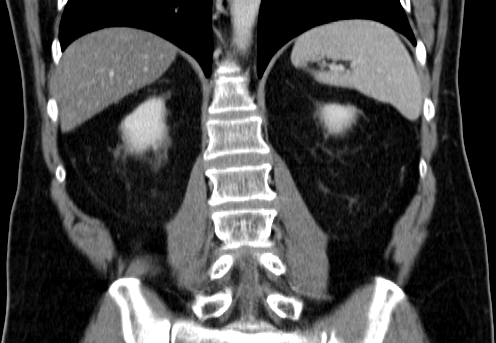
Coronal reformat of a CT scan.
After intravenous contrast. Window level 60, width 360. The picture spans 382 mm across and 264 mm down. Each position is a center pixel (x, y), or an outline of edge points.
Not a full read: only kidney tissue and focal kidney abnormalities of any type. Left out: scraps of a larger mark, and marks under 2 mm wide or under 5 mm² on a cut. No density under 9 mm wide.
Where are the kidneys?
Right kidney tissue: outline (152, 97) (161, 97) (165, 99) (165, 134) (161, 140) (153, 144) (153, 148) (144, 154) (131, 154) (130, 151) (133, 148) (133, 146) (130, 144) (129, 141) (126, 140) (122, 134) (122, 123) (129, 113) (131, 113) (136, 107) (148, 98). Left kidney tissue: outline (329, 103) (340, 104) (346, 107) (350, 107) (352, 109) (354, 113) (354, 117) (351, 121) (351, 126) (350, 127) (344, 129) (342, 132) (339, 133) (331, 133) (326, 130) (325, 125) (323, 123) (323, 108) (326, 104).
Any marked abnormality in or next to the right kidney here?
No. No focal abnormality is recorded in the right kidney on this cut.
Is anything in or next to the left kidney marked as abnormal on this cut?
No. No focal abnormality is recorded in the left kidney on this cut.